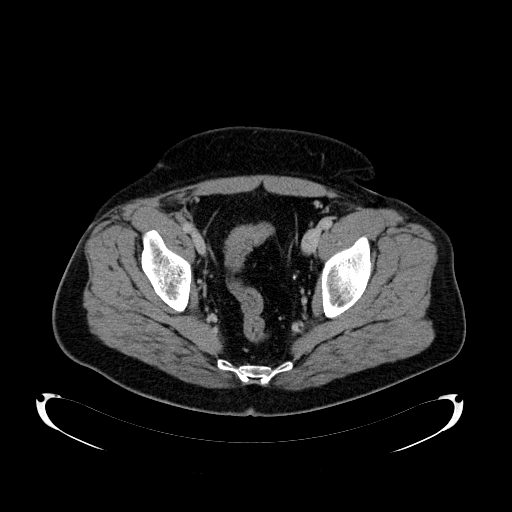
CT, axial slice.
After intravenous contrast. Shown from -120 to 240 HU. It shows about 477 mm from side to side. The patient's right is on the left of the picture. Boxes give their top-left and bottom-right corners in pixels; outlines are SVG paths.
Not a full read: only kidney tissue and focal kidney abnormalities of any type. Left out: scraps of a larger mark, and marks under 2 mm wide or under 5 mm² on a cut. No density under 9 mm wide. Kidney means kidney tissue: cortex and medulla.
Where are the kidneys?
No kidney is on this slice, which lies about 16 cm below the level of the kidneys.
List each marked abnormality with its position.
None.